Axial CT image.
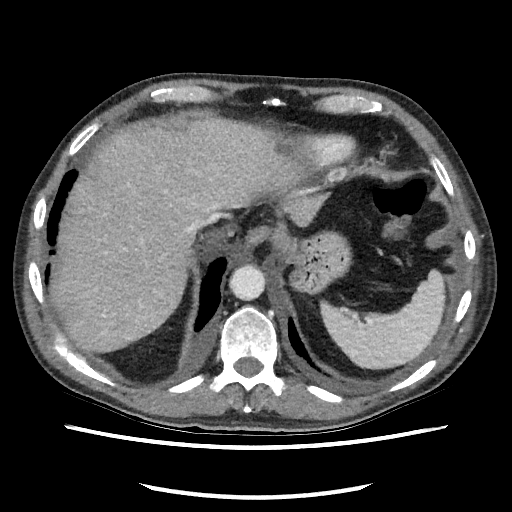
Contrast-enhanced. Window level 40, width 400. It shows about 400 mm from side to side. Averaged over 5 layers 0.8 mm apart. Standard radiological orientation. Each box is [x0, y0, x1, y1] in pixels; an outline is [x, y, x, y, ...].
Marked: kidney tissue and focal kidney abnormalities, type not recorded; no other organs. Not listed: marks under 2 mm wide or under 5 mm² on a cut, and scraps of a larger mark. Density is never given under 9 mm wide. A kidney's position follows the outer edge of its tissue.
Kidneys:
No kidney is on this slice, which lies less than 3 cm above the level of the kidneys.